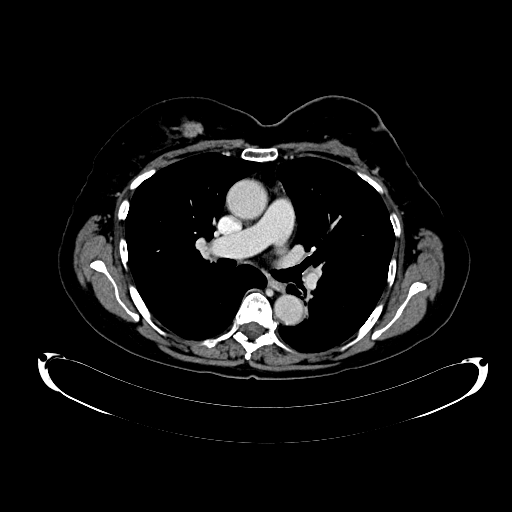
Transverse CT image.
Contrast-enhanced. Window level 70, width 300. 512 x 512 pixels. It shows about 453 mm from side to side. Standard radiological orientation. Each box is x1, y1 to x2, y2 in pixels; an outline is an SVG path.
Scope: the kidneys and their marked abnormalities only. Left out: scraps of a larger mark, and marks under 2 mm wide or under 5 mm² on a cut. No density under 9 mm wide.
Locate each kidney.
This slice is about 16 cm above the level of the kidneys and shows no kidney.
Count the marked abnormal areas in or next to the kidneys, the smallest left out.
None.